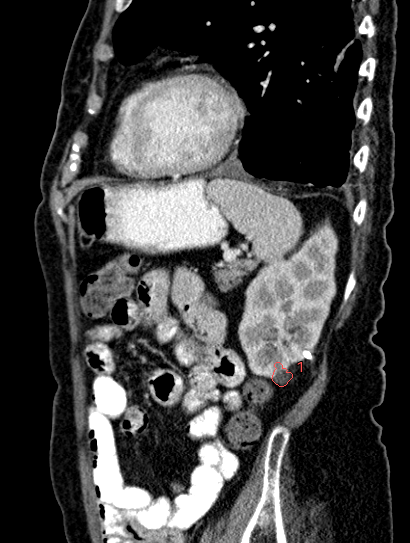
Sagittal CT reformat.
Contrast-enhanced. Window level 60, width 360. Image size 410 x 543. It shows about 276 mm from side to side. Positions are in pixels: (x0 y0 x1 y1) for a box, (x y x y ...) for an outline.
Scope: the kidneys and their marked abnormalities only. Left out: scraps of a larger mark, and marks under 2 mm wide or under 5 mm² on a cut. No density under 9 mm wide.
Left kidney tissue: outline (322 228 331 228 337 237 337 253 335 257 334 272 336 292 332 300 330 312 325 322 320 340 312 354 302 361 291 364 288 370 282 370 280 368 281 366 279 364 277 364 276 366 278 370 275 373 273 379 260 376 252 371 246 353 241 345 238 333 245 309 247 289 251 282 264 267 269 265 275 259 289 259 294 253 296 253 299 250 300 247 315 231).
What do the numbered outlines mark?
1. 15 by 12 mm focal lesion of the left kidney, lower third, about 10 HU inside, lower than the kidney tissue beside it (about 105 HU).